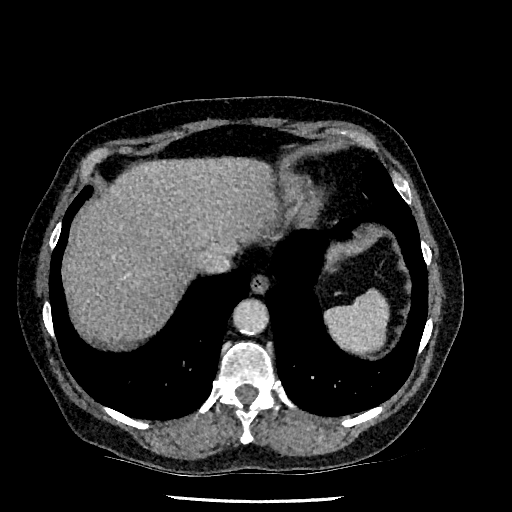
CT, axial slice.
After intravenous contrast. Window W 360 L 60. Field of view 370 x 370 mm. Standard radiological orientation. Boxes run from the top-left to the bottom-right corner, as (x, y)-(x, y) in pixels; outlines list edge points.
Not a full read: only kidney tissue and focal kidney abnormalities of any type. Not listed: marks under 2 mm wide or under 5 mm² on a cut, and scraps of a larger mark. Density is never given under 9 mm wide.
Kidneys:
This slice is about 4 cm above the level of the kidneys and shows no kidney.